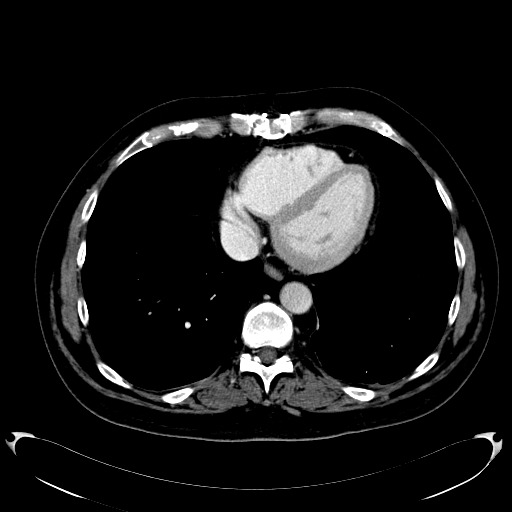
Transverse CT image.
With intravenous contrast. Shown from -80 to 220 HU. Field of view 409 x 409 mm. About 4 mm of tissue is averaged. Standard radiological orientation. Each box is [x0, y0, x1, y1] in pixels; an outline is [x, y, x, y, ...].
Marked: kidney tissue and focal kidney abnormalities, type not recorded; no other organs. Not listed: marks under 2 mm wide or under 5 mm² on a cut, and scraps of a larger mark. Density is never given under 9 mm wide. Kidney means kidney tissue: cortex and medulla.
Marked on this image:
No kidney is on this slice, which lies roughly 4 cm above the level of the kidneys.